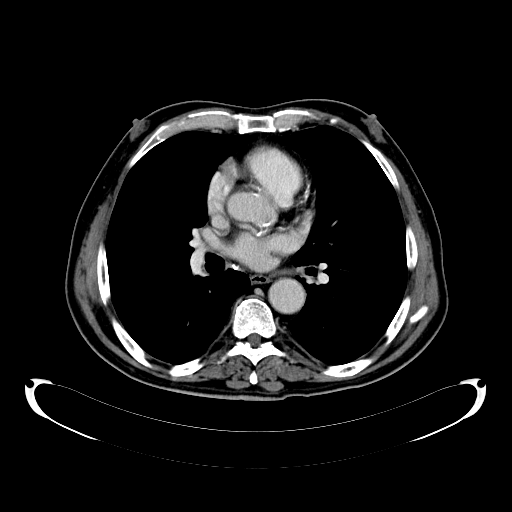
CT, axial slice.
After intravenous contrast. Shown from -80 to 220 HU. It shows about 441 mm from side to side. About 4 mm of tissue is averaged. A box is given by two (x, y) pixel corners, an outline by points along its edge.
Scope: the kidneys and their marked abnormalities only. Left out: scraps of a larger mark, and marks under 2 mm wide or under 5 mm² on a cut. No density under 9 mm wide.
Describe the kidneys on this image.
This slice is roughly 12 cm above the level of the kidneys and shows no kidney.